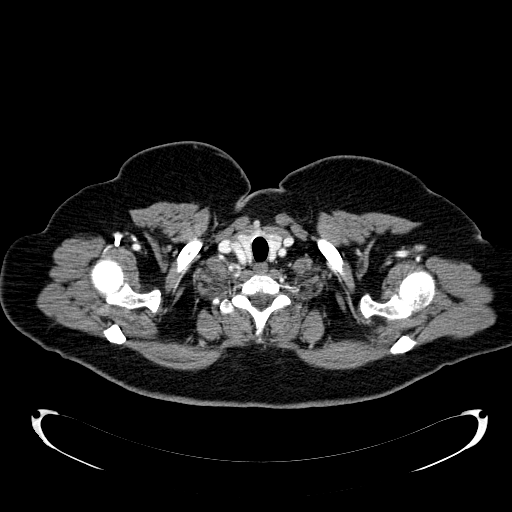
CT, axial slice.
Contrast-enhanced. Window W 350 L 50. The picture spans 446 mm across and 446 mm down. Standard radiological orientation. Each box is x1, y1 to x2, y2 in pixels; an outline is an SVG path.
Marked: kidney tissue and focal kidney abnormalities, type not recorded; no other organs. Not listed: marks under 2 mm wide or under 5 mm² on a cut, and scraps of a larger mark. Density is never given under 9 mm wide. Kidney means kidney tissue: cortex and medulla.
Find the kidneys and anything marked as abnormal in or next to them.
This slice is about 27 cm above the level of the kidneys and shows no kidney.